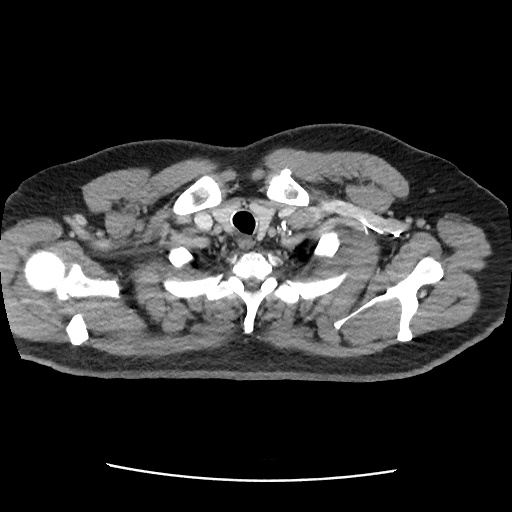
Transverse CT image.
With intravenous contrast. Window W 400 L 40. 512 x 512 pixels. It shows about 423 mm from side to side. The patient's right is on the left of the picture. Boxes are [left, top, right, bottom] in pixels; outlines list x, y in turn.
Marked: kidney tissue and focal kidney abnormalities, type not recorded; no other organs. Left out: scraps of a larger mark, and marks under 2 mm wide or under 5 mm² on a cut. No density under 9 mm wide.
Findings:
This slice is about 27 cm above the level of the kidneys and shows no kidney.